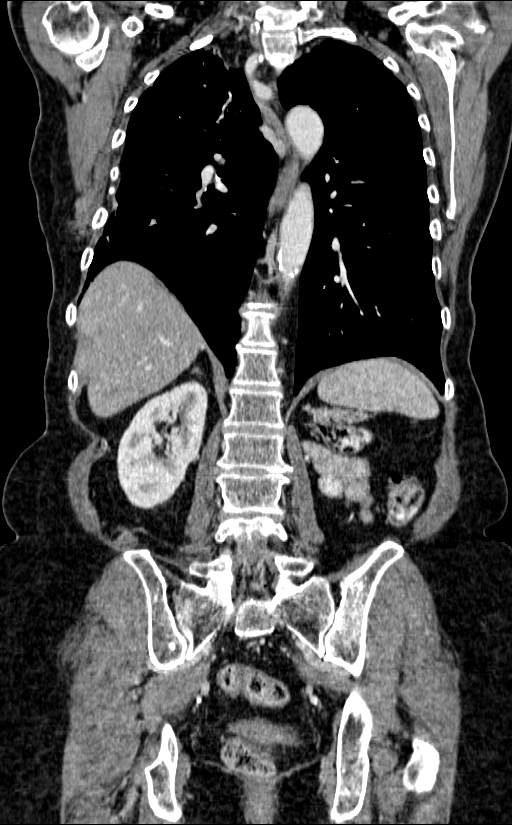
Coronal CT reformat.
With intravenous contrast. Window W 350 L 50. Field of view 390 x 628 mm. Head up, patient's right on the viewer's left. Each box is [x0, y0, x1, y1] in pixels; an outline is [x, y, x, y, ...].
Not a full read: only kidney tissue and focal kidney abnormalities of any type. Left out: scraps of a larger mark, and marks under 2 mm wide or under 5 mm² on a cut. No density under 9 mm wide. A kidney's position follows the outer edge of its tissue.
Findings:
Right kidney tissue: [116, 380, 209, 510]. The left kidney is absent.